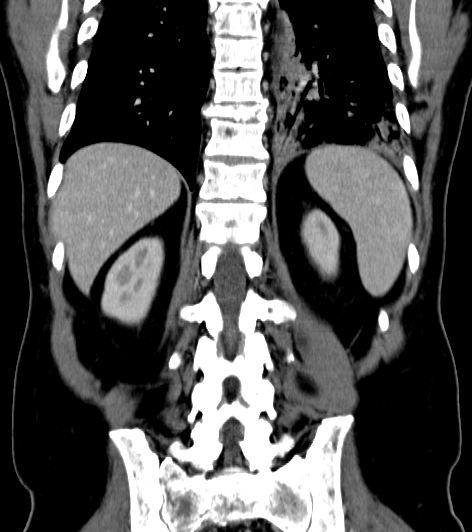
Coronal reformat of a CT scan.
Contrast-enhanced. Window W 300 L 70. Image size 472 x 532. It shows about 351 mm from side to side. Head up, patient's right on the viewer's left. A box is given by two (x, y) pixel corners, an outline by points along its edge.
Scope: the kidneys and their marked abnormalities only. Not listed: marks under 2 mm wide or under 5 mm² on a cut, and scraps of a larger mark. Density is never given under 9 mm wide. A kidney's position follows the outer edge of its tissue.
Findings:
Right kidney tissue: (101, 236)-(165, 325). Left kidney (300, 208)-(342, 277).
No focal abnormality is marked in either kidney on this image.